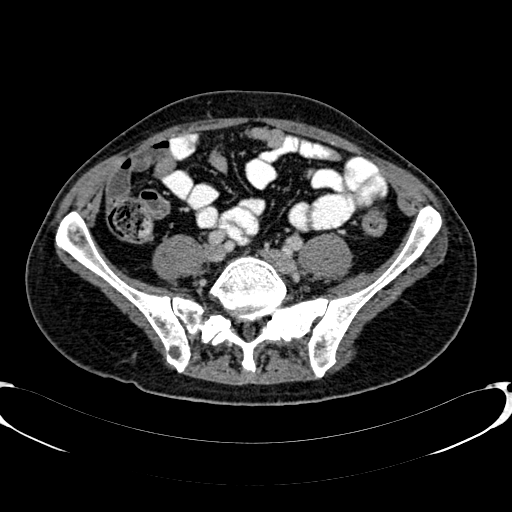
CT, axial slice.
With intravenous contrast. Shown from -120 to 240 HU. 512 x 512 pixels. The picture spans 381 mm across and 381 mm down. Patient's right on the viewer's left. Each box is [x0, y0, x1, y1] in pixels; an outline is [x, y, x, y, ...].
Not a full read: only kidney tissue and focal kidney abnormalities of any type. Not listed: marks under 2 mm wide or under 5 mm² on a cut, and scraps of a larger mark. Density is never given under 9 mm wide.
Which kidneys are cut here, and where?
This slice is about 7 cm below the level of the kidneys and shows no kidney.
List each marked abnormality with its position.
None.